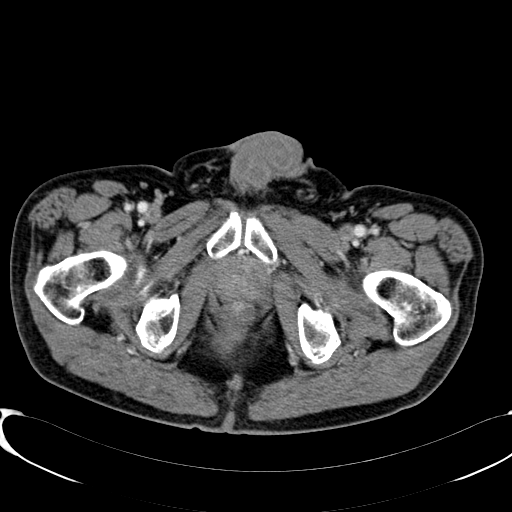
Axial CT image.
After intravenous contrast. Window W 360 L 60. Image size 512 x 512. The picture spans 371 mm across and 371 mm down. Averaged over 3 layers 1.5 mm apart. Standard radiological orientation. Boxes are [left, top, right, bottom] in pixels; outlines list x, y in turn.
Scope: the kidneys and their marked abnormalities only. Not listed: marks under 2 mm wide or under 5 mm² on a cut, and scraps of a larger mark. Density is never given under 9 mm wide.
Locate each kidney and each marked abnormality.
The slice lies below the level of the kidneys, by roughly 21 cm; no kidney tissue is cut.